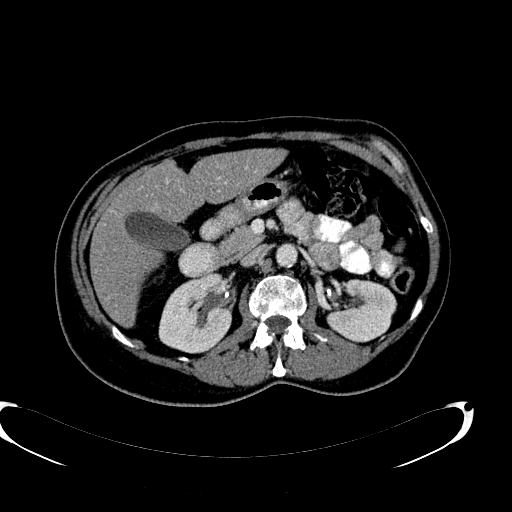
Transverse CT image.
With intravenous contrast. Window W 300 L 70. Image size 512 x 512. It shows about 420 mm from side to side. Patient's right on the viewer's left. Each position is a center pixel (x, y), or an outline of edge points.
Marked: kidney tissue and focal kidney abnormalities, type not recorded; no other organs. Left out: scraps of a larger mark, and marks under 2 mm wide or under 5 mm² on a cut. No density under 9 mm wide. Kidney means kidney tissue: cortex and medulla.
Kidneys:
Right kidney tissue: outline (211, 274) (221, 275) (221, 280) (204, 297) (192, 304) (192, 307) (197, 311) (195, 315) (194, 326) (196, 327) (204, 324) (207, 321) (210, 312) (214, 309) (218, 307) (228, 308) (231, 311) (231, 324) (227, 333) (217, 344) (208, 350) (200, 353) (188, 353) (185, 351) (181, 351) (167, 344) (164, 340) (162, 341) (159, 337) (160, 321) (164, 309) (172, 294) (182, 285) (192, 282) (196, 279) (209, 276); the slice crosses its interpolar region. Left kidney tissue: outline (352, 279) (368, 280) (369, 282) (383, 285) (393, 293) (396, 300) (395, 311) (393, 316) (391, 317) (391, 324) (388, 332) (373, 340) (365, 341) (364, 343) (357, 343) (356, 341) (346, 339) (344, 336) (335, 332) (330, 327) (327, 321) (327, 316) (329, 313) (351, 310) (361, 305) (362, 303) (359, 300) (351, 298) (345, 291) (345, 283), at the level of its interpolar region.
No focal abnormality is marked in either kidney on this image.